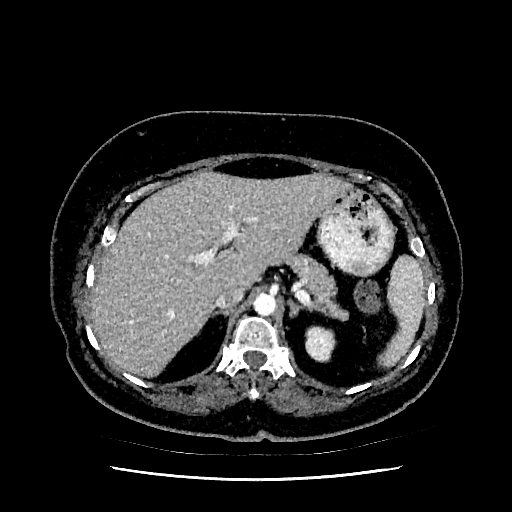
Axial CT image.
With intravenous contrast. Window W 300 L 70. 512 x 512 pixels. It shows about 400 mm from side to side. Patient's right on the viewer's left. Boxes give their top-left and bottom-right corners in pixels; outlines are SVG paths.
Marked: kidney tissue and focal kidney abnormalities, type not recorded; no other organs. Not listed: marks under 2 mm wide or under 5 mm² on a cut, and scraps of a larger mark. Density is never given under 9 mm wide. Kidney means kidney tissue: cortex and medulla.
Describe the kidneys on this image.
No right kidney on this image. Left kidney tissue: x1=303 y1=323 x2=339 y2=364, cut through its upper pole.
No focal abnormality is marked in the left kidney on this image.